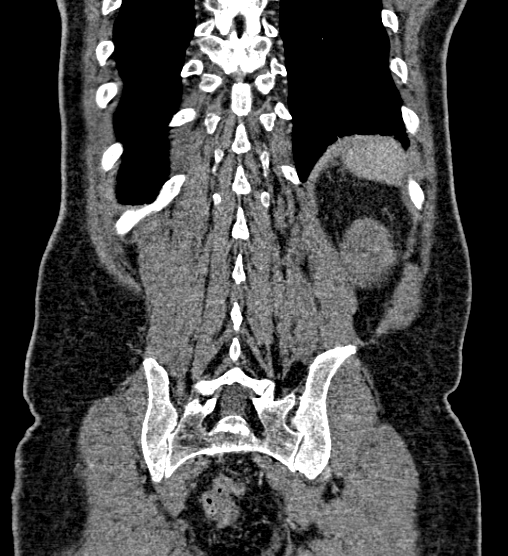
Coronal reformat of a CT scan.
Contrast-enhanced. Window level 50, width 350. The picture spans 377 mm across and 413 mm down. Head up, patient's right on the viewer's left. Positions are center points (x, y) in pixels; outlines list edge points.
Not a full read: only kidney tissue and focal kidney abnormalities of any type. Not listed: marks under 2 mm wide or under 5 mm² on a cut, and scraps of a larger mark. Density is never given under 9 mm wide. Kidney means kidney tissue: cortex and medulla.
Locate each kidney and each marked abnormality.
No right kidney on this image. Left kidney tissue: outline (361, 221) (379, 222) (386, 237) (395, 246) (394, 260) (388, 273) (383, 277) (357, 278) (348, 272) (347, 267) (344, 263) (343, 256) (350, 229) (354, 224).
The left kidney shows no marked focal abnormality here.